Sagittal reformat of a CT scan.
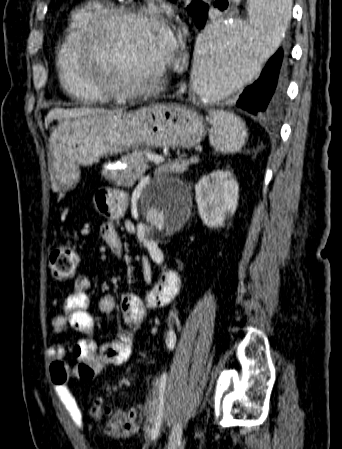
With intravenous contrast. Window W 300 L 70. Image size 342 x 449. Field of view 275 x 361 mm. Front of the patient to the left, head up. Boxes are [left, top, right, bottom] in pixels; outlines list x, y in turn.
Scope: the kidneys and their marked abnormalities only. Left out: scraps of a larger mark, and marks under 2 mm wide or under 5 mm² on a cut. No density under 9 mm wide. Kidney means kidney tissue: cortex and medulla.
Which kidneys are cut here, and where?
Left kidney tissue: outline [214, 170, 231, 170, 239, 183, 239, 203, 237, 205, 237, 209, 234, 214, 231, 214, 229, 211, 227, 211, 223, 214, 226, 216, 227, 222, 226, 225, 221, 229, 210, 229, 204, 224, 200, 218, 198, 205, 195, 199, 196, 183, 206, 173, 210, 173].
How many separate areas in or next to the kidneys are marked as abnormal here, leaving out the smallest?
Two.
- Left renal abnormality, upper pole, at [206, 176, 215, 182].
- The left kidney has an abnormality of 0.7 x 0.6 cm, posterior part, at [222, 210, 232, 219].